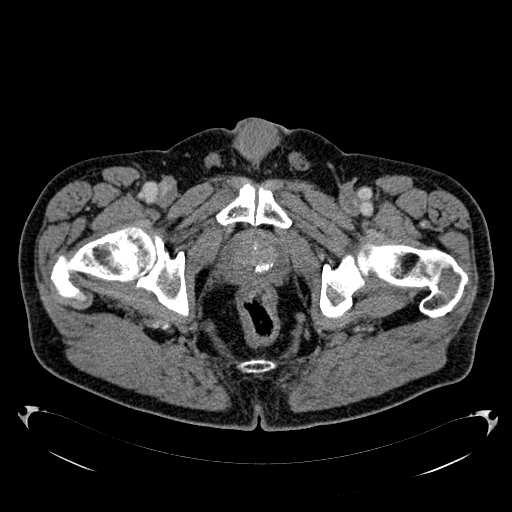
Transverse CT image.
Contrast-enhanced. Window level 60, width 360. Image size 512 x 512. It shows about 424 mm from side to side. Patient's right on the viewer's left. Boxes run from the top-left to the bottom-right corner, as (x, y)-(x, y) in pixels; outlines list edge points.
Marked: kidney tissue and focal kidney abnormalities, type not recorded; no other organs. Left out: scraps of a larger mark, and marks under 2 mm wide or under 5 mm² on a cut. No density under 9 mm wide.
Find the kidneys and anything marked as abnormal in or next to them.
The slice lies below the level of the kidney, by about 20 cm; no kidney tissue is cut.